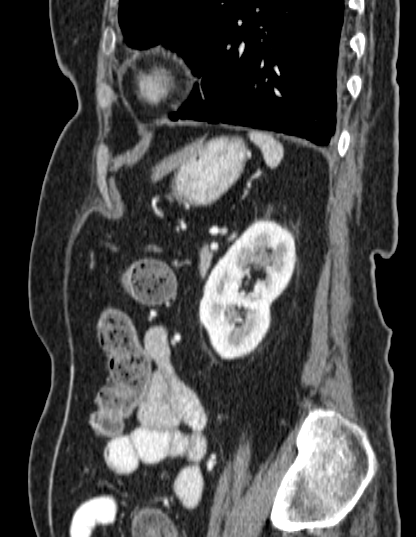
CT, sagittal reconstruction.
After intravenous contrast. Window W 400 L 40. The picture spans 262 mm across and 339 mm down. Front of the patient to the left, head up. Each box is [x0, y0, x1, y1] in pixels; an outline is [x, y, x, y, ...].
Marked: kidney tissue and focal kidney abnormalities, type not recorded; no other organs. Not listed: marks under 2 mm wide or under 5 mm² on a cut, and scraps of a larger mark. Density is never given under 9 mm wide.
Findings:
Left kidney [198, 217, 296, 361].
No lesion is recorded in the left kidney on this cut.